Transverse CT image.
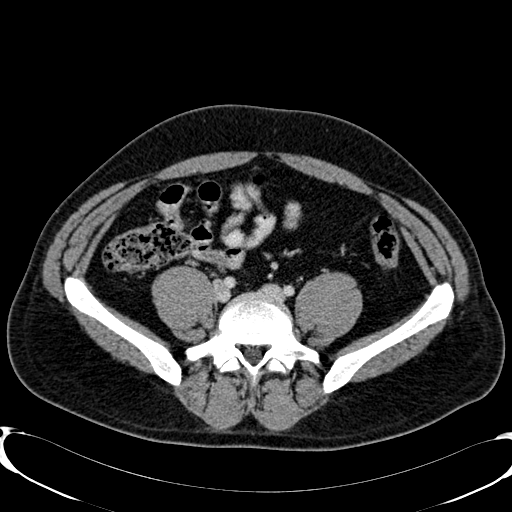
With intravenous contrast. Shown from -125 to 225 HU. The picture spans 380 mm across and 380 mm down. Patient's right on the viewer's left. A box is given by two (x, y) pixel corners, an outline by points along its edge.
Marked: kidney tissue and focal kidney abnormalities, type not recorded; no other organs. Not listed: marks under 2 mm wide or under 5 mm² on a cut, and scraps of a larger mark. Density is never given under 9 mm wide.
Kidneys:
This slice is roughly 9 cm below the level of the kidneys and shows no kidney.